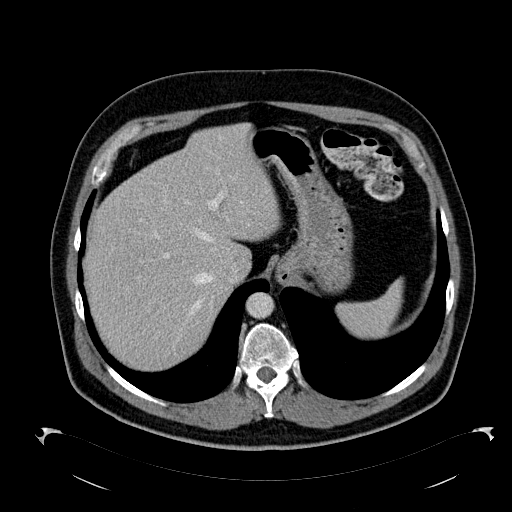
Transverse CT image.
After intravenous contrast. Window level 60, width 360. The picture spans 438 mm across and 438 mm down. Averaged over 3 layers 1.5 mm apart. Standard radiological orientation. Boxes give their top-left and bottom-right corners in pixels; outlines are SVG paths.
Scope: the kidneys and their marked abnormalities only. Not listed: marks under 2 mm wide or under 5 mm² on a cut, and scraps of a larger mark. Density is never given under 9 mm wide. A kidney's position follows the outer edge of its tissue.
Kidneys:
The slice lies above the level of the kidneys, by roughly 4 cm; no kidney tissue is cut.